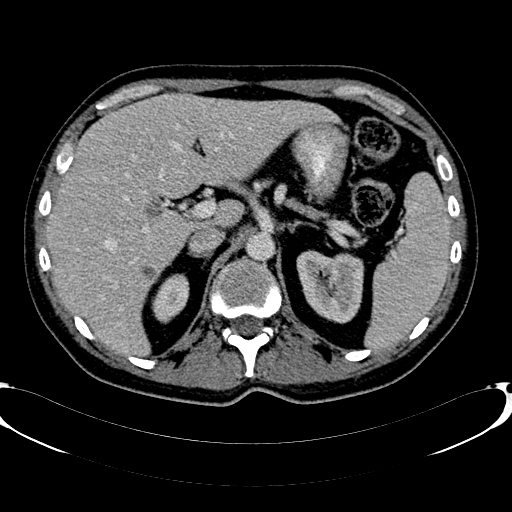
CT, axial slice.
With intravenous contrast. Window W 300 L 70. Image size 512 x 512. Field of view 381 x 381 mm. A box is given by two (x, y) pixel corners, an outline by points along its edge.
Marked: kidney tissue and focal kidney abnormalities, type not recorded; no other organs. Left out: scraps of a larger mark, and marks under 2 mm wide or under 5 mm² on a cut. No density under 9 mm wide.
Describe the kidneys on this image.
Right kidney (150, 272)-(191, 323); the slice crosses its upper pole. Left kidney tissue: (294, 249)-(366, 325).
No focal lesion is recorded in either kidney on this cut.